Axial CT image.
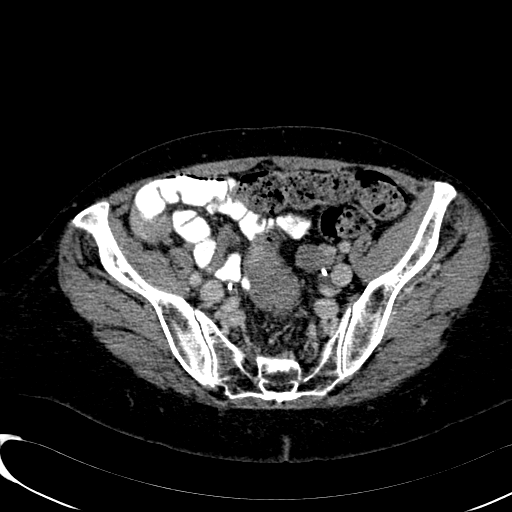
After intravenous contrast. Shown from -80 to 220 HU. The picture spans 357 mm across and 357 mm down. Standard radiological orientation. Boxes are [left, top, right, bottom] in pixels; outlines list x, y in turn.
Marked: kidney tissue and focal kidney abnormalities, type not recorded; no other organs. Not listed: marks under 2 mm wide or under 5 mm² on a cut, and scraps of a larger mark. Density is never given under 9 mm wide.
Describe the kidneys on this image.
This slice is roughly 10 cm below the level of the kidneys and shows no kidney.